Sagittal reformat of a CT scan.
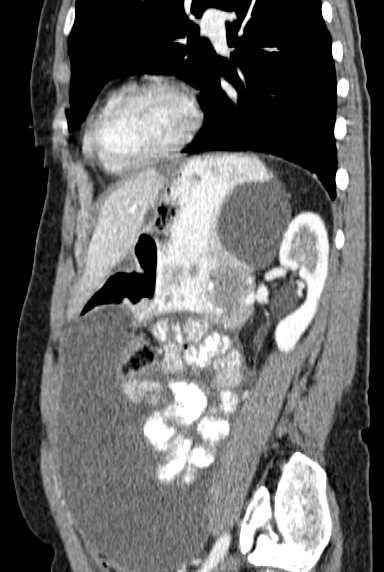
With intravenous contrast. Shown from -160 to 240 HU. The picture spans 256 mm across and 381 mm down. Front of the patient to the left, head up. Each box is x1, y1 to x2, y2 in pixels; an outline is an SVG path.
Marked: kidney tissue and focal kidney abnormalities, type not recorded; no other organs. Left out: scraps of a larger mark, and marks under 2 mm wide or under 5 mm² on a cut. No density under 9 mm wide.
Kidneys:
Left kidney tissue: x1=274 y1=210 x2=330 y2=351.
The left kidney shows no marked focal lesion here.